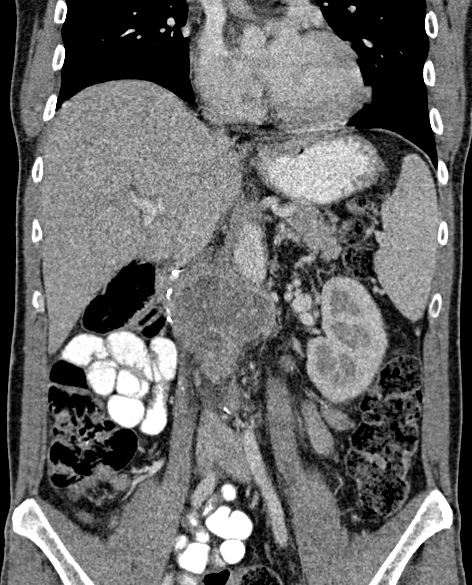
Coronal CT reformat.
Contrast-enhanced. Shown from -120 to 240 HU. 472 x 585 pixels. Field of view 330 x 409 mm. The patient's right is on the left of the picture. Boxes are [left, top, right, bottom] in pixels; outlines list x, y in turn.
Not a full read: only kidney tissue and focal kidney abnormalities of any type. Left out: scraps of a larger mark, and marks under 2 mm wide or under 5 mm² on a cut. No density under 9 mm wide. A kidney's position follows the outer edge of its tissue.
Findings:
No right kidney on this image. The left renal parenchyma is at [305, 275, 389, 403].
No focal lesion is recorded in the left kidney on this cut.